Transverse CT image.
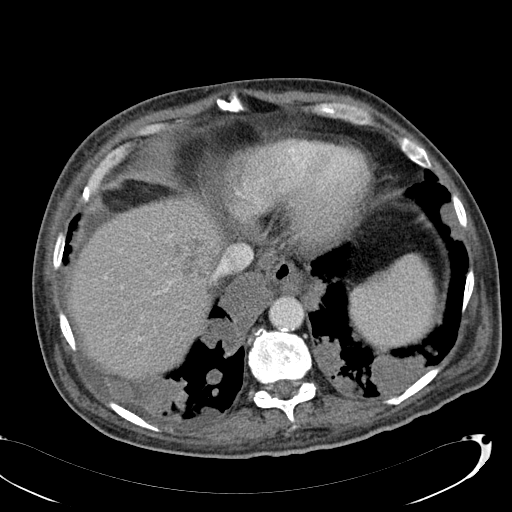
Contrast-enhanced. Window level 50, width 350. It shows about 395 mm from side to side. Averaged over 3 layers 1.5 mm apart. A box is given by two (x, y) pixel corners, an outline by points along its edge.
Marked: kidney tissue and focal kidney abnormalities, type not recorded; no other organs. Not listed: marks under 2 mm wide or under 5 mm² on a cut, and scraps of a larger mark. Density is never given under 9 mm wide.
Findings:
The slice lies above the level of the kidneys, by roughly 4 cm; no kidney tissue is cut.